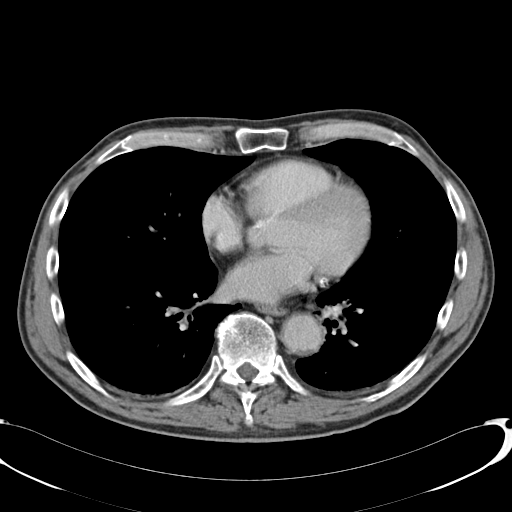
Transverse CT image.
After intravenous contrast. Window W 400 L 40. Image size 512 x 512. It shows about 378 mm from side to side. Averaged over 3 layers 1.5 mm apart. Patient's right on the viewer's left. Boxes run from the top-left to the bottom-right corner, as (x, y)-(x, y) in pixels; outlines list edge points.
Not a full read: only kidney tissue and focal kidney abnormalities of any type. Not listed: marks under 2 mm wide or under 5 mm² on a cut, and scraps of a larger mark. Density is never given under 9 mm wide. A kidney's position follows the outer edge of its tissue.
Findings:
This slice is about 12 cm above the level of the kidneys and shows no kidney.